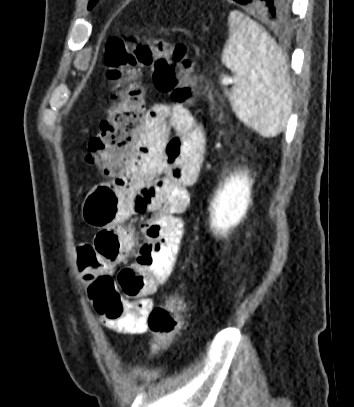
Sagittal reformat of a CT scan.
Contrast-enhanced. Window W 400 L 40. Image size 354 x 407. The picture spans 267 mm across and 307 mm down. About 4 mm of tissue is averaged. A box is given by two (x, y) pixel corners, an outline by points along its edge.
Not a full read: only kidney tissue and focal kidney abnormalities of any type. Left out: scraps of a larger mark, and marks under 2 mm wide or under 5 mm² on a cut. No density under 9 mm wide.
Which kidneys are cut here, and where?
Left kidney tissue: outline (232, 174) (247, 176) (250, 180) (250, 203) (242, 219) (239, 222) (226, 231) (216, 230) (211, 225) (211, 205) (213, 203) (215, 194) (224, 184) (224, 178).
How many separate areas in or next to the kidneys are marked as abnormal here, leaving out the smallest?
One.
- The left kidney has a focal lesion of 9 by 7 mm, at (220, 165)-(232, 178).